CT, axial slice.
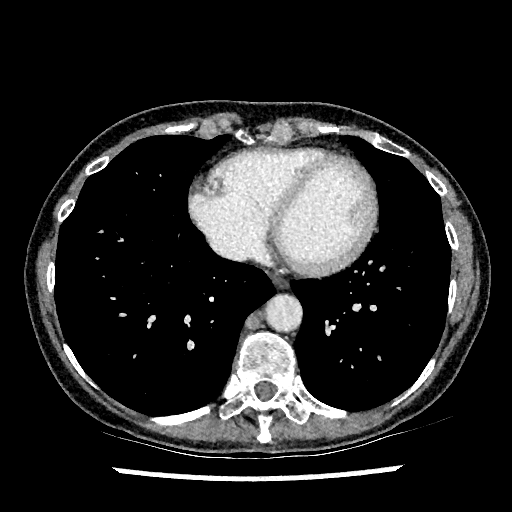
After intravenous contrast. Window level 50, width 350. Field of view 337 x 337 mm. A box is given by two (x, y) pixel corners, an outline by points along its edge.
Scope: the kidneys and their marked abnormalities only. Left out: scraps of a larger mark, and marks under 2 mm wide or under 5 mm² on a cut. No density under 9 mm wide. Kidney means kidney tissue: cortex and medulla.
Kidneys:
No kidney is on this slice, which lies about 7 cm above the level of the kidneys.